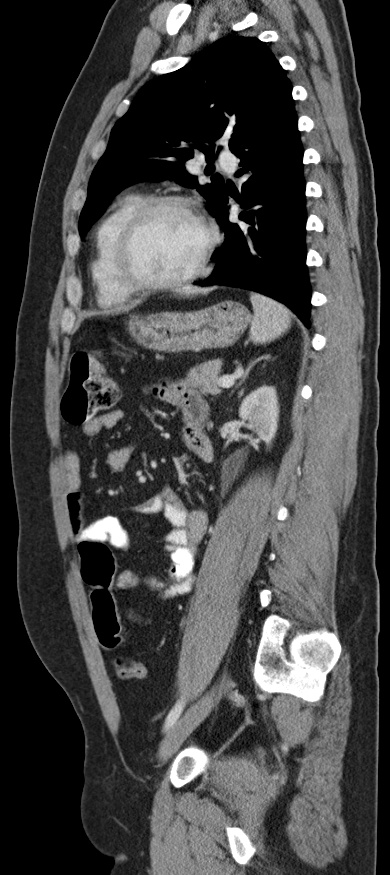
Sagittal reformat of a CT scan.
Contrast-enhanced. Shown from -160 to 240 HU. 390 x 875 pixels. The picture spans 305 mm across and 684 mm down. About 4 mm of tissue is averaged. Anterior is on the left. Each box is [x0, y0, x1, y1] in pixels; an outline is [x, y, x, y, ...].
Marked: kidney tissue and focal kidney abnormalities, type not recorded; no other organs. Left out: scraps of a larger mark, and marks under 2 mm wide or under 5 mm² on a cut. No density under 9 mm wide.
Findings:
Left kidney [237, 383, 280, 448].
The left kidney shows no marked lesion here.